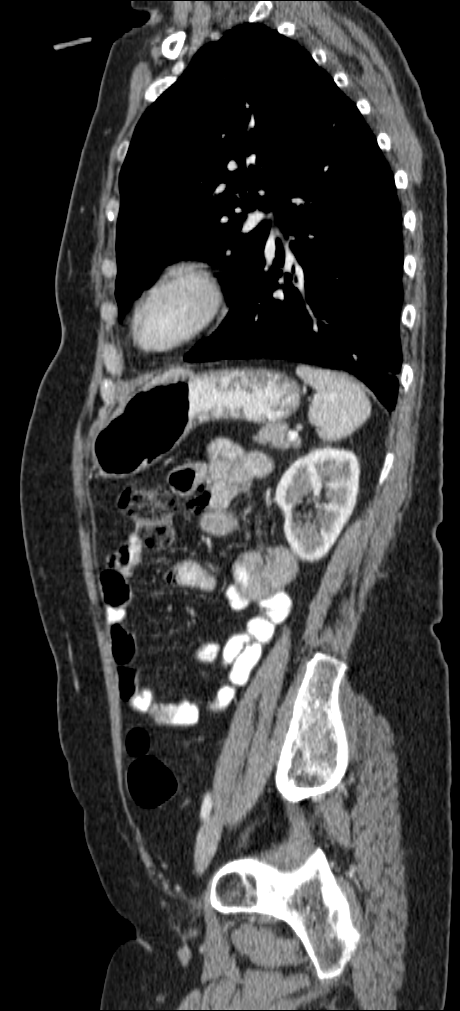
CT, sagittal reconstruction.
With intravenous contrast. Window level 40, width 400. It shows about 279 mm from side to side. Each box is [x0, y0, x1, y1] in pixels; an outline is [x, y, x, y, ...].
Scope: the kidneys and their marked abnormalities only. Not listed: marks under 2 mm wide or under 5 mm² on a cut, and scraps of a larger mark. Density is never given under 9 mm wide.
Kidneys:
The left renal parenchyma is at [273, 446, 361, 564].
No focal lesion is recorded in the left kidney on this cut.